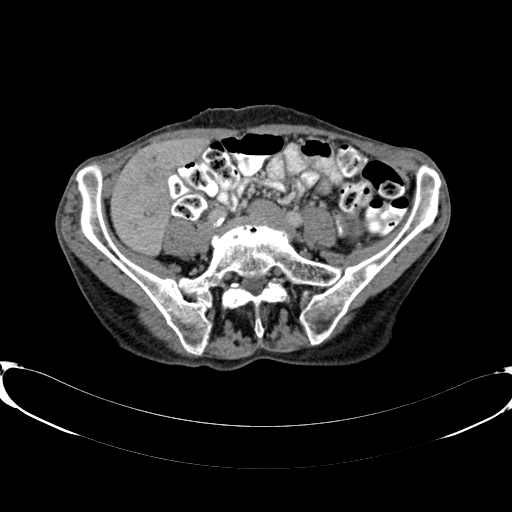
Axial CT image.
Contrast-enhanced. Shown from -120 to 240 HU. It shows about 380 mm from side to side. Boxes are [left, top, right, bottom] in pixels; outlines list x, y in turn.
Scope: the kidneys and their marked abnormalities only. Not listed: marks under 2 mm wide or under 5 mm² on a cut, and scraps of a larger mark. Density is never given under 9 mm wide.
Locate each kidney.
This slice is about 4 cm below the level of the kidneys and shows no kidney.
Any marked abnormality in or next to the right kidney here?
No.
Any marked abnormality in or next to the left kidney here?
No.